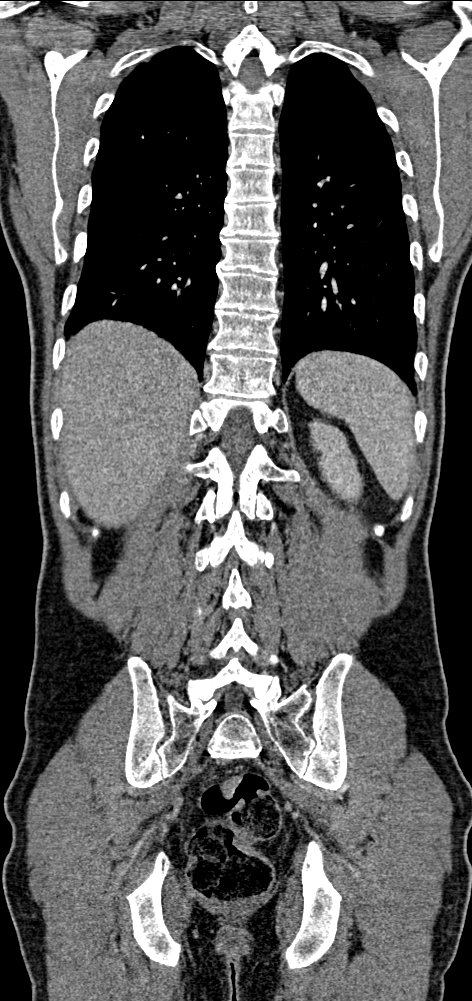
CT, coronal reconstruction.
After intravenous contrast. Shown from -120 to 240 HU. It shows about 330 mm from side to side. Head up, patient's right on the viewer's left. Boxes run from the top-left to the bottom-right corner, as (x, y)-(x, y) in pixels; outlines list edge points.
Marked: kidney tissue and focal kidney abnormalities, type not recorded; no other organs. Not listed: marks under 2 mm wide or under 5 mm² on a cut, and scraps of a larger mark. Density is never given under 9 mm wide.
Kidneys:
The right kidney is not seen on this cut. Left kidney tissue: (308, 418)-(364, 504).
No focal lesion is recorded in the left kidney on this cut.